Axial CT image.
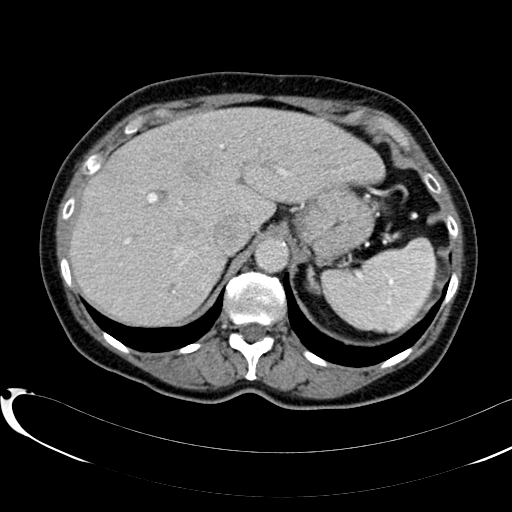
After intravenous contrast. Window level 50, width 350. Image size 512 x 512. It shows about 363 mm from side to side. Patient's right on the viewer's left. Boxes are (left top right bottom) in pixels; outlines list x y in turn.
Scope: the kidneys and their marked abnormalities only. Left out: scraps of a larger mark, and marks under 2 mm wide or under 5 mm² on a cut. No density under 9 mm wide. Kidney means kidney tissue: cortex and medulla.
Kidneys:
This slice is less than 3 cm above the level of the kidneys and shows no kidney.